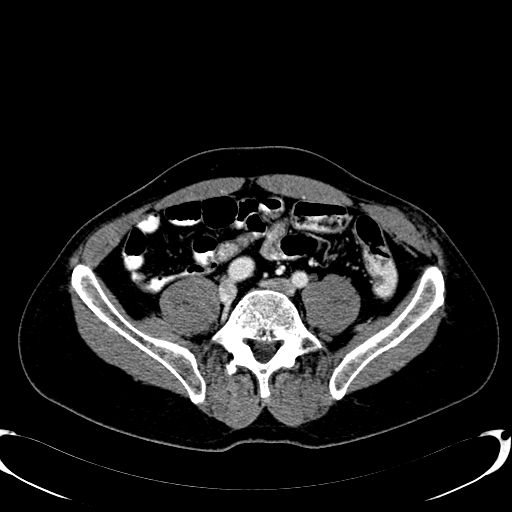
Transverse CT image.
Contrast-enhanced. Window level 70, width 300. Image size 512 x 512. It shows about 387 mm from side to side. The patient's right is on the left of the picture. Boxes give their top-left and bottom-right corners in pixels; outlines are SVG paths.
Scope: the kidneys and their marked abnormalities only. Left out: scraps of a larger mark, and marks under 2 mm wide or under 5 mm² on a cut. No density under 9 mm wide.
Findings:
This slice is roughly 9 cm below the level of the kidney and shows no kidney.